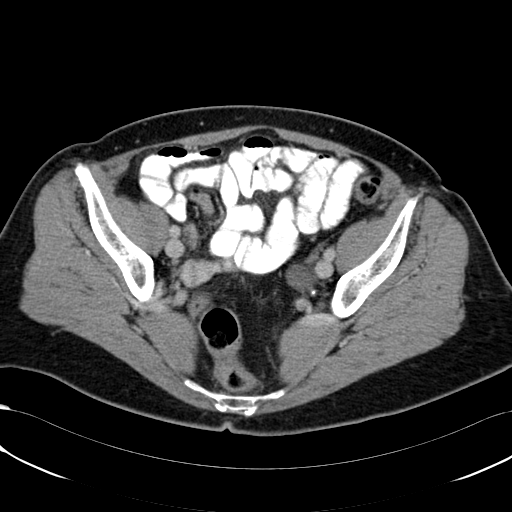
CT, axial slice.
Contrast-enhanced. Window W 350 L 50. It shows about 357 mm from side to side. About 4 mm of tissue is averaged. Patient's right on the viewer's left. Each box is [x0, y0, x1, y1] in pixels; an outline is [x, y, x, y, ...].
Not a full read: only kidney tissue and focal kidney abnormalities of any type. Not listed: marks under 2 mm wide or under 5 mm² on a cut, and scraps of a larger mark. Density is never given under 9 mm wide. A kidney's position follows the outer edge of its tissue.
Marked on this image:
The slice lies below the level of the kidneys, by about 7 cm; no kidney tissue is cut.